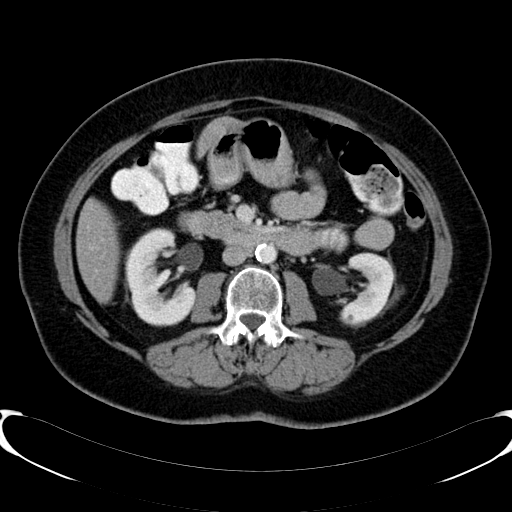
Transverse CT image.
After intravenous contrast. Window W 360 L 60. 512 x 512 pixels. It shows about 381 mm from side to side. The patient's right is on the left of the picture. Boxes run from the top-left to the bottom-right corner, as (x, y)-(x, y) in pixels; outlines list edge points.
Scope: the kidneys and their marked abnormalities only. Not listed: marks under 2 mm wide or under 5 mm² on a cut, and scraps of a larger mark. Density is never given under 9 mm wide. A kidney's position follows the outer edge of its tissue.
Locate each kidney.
Right kidney tissue: (126, 228)-(197, 327). Left kidney tissue: (340, 250)-(395, 329).
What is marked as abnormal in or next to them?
- Focal lesion of the left kidney, at (347, 314)-(354, 322); smaller than 5 mm in this plane.
No focal lesion is recorded in the right kidney on this cut.